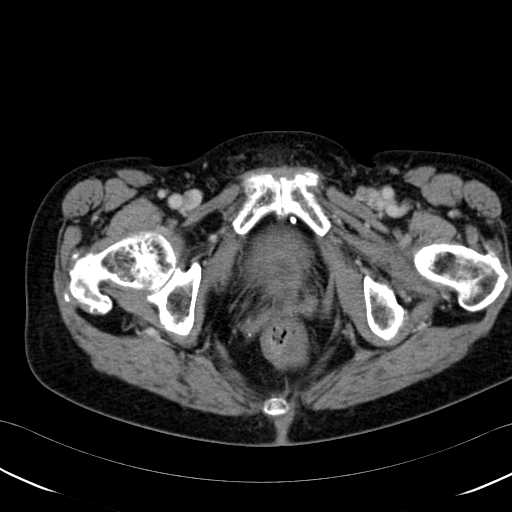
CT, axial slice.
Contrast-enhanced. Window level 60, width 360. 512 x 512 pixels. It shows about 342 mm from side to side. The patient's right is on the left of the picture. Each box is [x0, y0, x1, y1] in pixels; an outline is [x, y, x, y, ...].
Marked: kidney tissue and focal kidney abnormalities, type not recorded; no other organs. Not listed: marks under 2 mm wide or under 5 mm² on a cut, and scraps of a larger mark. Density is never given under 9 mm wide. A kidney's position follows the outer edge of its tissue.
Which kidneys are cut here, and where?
No kidney is on this slice, which lies roughly 15 cm below the level of the kidneys.
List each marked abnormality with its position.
None.